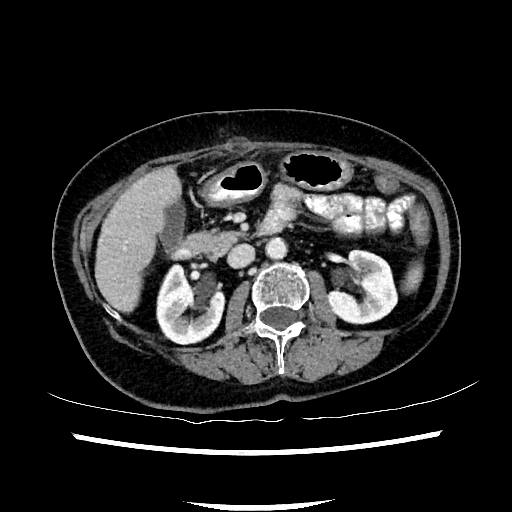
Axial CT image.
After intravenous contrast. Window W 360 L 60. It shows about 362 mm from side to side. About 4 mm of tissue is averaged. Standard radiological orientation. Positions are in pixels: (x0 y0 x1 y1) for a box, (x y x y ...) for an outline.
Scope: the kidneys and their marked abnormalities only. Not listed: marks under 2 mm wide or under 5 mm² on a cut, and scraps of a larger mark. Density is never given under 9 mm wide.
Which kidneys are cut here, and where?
Right kidney tissue: (156 264 227 347), at the level of its mid portion. Left kidney tissue: (327 248 400 326); the slice crosses its mid portion.
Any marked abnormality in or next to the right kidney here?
None to list on this cut.
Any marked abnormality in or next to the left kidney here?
None to list on this cut.